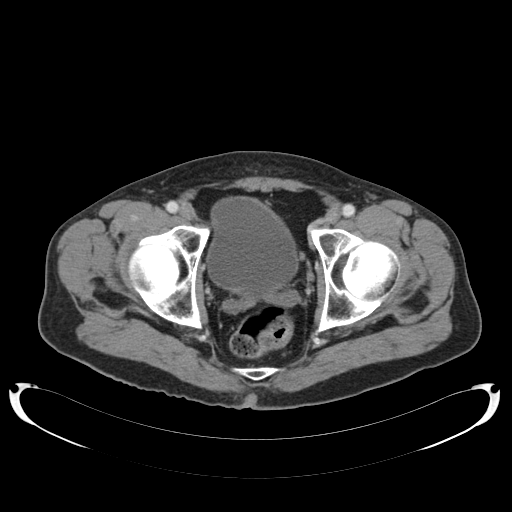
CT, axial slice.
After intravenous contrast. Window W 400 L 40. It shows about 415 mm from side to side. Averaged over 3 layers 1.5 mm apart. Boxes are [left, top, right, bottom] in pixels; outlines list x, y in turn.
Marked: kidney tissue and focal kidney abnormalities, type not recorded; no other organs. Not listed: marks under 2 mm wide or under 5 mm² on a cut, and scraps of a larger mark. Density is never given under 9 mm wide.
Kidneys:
The slice lies below the level of the kidneys, by roughly 17 cm; no kidney tissue is cut.